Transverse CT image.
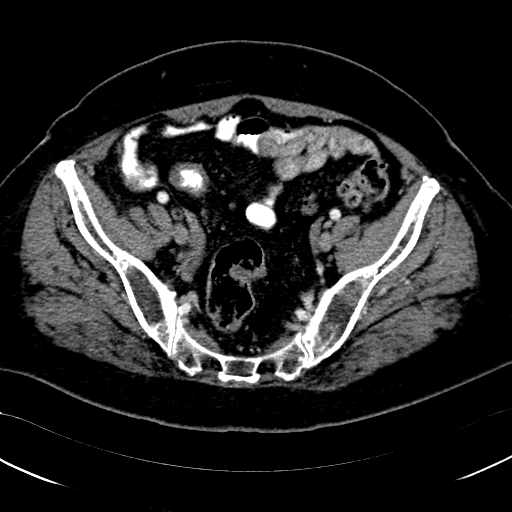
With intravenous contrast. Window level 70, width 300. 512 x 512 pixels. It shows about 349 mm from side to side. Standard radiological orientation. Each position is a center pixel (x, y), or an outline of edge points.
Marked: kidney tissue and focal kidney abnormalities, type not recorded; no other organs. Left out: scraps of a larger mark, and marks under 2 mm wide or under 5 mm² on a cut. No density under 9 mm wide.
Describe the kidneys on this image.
This slice is roughly 9 cm below the level of the kidneys and shows no kidney.